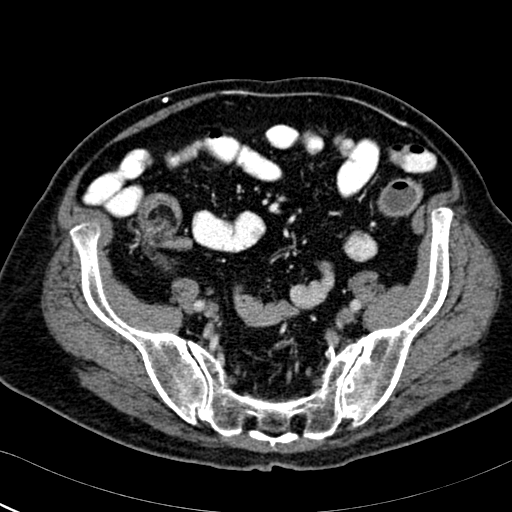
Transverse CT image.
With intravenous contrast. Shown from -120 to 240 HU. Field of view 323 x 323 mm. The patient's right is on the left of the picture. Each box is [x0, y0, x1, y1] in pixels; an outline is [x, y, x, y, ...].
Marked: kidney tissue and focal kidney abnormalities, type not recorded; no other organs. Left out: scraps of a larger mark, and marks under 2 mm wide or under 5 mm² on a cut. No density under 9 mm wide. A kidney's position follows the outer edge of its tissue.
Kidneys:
This slice is about 9 cm below the level of the kidneys and shows no kidney.